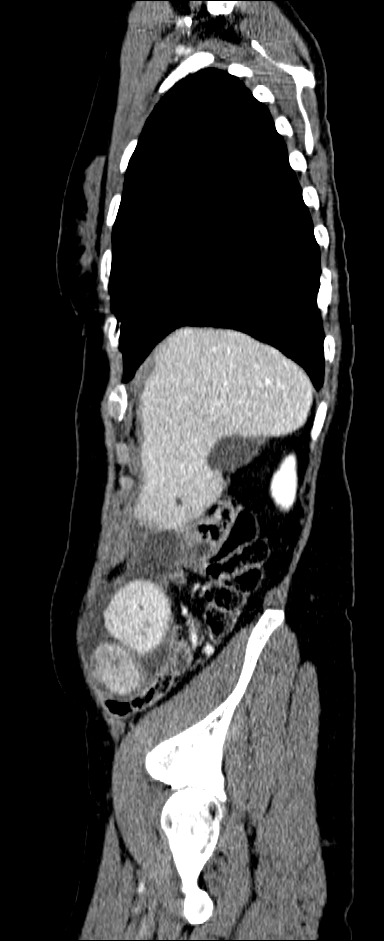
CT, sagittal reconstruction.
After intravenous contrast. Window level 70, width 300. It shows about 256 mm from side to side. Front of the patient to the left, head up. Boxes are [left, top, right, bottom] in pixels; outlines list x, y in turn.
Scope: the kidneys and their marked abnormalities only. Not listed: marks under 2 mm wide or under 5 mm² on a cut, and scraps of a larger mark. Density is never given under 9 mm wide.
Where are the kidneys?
The right renal parenchyma is at [270, 455, 300, 509].
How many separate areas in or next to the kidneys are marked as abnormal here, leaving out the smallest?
None.
The right kidney shows no marked focal lesion here.